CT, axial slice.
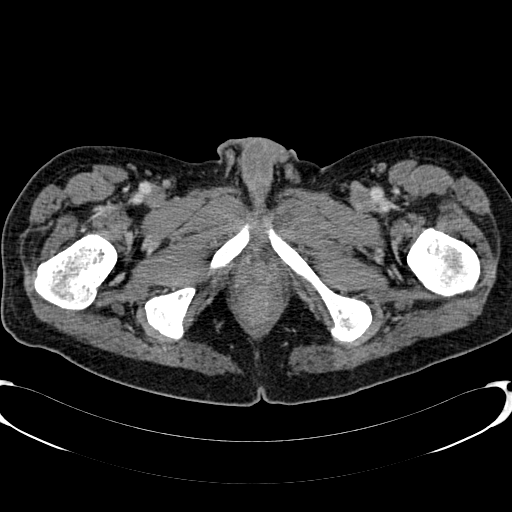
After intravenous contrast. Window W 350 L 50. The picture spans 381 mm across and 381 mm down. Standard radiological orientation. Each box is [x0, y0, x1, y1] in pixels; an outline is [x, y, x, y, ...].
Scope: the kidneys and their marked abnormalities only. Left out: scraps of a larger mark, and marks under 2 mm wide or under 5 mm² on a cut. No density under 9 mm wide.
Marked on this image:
The slice lies below the level of the kidneys, by roughly 24 cm; no kidney tissue is cut.